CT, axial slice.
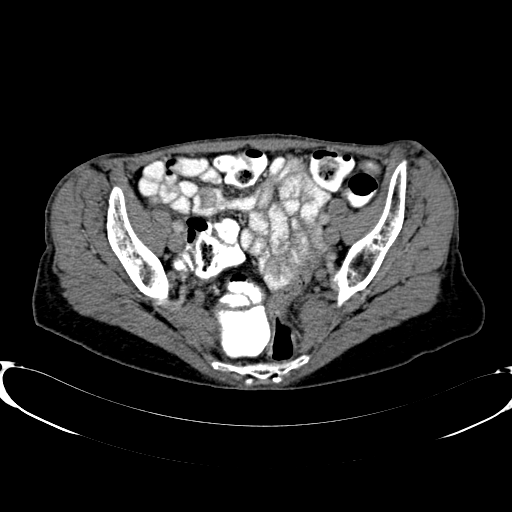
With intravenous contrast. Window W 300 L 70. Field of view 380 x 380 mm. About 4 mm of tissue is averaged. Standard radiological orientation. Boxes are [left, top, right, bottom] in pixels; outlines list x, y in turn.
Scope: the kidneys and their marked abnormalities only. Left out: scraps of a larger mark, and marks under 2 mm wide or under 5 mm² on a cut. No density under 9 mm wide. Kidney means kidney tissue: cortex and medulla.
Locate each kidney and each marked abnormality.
The slice lies below the level of the kidneys, by roughly 9 cm; no kidney tissue is cut.